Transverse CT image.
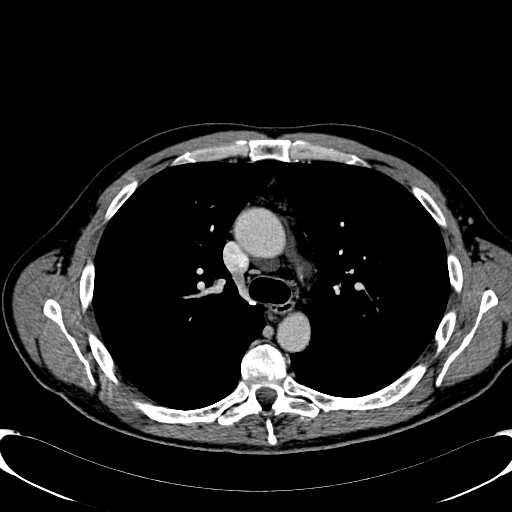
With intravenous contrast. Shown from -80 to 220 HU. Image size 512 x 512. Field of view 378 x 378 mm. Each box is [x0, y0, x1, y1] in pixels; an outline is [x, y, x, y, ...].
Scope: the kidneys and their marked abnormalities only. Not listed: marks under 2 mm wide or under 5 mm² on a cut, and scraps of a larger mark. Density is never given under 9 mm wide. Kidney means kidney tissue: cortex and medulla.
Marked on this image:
This slice is roughly 19 cm above the level of the kidney and shows no kidney.